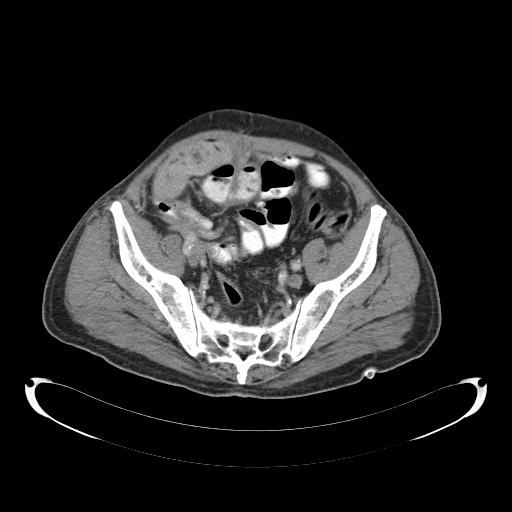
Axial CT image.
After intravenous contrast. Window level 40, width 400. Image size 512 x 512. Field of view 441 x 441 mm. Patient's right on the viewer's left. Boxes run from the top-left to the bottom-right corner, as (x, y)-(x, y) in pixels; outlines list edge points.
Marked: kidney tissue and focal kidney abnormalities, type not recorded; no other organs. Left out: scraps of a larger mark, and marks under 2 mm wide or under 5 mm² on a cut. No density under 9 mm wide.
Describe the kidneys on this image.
No kidney is on this slice, which lies roughly 6 cm below the level of the kidneys.